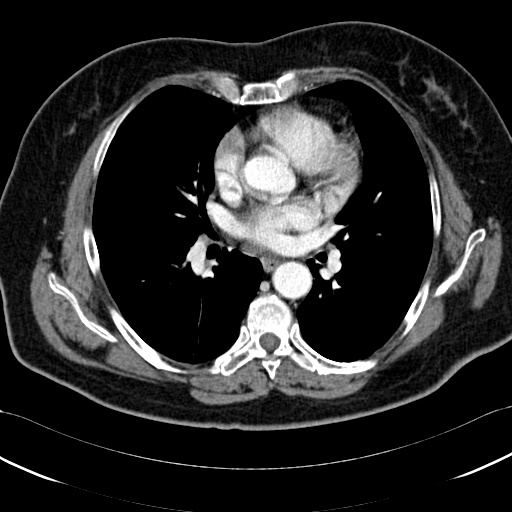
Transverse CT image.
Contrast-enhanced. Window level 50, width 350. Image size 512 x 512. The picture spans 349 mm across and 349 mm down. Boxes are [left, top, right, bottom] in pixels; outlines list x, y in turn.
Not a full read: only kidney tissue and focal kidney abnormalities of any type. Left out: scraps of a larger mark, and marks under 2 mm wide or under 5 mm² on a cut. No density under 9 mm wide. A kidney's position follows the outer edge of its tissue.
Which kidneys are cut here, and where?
This slice is roughly 10 cm above the level of the kidneys and shows no kidney.
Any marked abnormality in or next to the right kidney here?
No.
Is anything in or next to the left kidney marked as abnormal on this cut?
No.